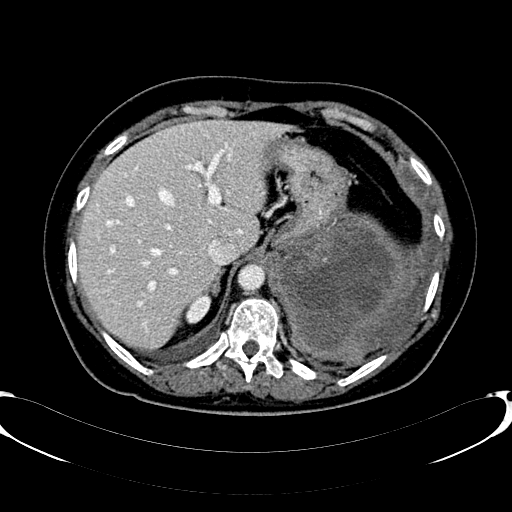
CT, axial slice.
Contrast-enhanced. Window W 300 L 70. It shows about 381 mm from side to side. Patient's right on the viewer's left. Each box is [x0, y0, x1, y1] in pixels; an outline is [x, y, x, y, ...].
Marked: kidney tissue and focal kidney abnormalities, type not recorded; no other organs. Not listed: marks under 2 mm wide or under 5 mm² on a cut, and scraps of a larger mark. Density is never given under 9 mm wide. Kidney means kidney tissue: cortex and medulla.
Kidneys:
The right renal parenchyma is at [184, 295, 213, 325], cut through its upper pole. No left kidney on this image.
No focal abnormality is marked in the right kidney on this image.